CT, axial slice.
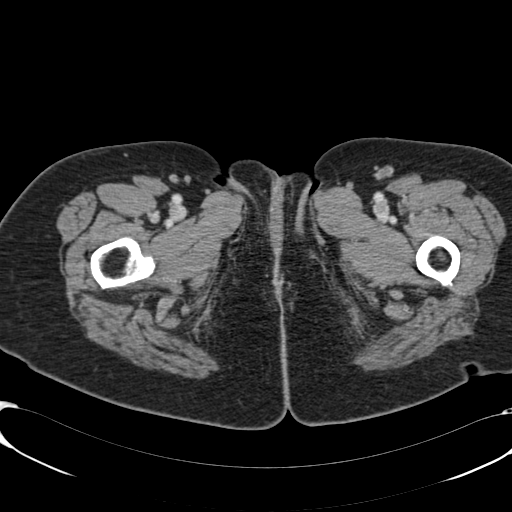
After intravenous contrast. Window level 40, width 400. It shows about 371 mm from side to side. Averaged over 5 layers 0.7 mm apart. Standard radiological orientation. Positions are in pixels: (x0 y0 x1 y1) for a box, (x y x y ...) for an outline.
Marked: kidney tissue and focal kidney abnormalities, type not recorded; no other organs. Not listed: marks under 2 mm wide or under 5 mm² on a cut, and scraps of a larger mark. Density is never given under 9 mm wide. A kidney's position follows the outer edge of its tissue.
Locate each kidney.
No kidney is on this slice, which lies roughly 24 cm below the level of the kidneys.
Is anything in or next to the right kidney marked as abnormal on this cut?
No.
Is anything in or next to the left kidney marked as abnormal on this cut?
No.